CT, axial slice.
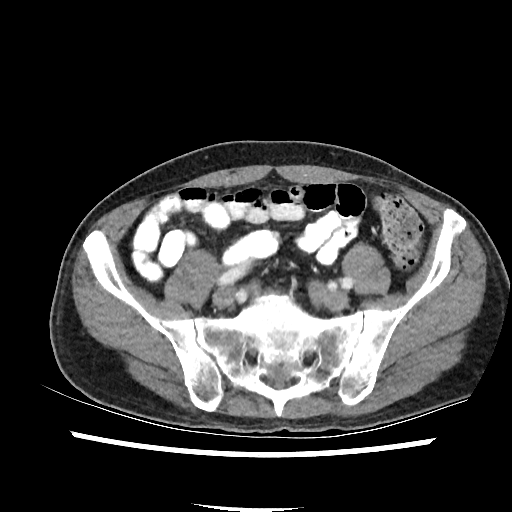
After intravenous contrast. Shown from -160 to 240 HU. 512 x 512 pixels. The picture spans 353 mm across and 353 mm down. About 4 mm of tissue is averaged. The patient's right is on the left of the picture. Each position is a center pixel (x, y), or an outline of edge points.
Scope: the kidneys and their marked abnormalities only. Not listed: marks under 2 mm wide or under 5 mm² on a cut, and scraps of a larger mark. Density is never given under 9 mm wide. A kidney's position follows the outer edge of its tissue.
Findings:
This slice is about 9 cm below the level of the kidneys and shows no kidney.